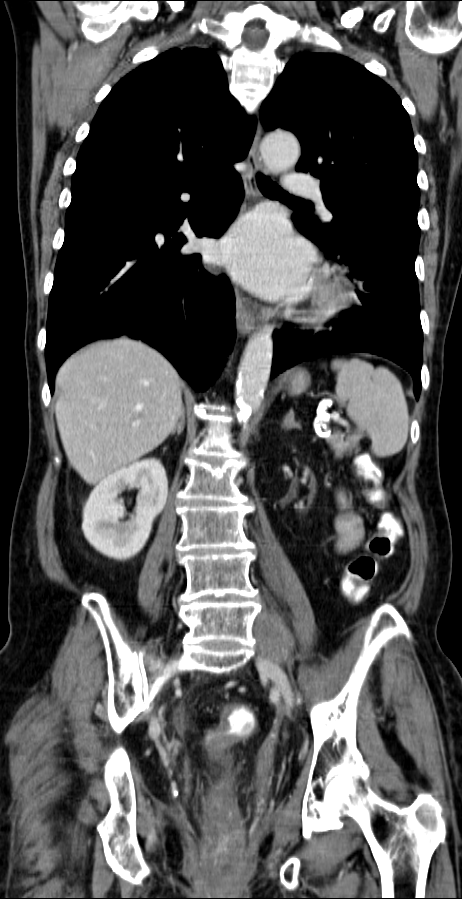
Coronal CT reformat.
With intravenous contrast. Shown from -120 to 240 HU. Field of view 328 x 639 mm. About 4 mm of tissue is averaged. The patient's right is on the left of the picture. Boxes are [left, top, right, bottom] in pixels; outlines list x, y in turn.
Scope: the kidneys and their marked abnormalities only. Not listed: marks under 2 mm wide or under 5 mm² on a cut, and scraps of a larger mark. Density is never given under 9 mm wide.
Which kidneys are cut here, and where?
Right kidney [80, 458, 170, 562]. The left kidney is barely touched by this cut.
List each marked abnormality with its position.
No focal abnormality is marked in the right kidney on this image.